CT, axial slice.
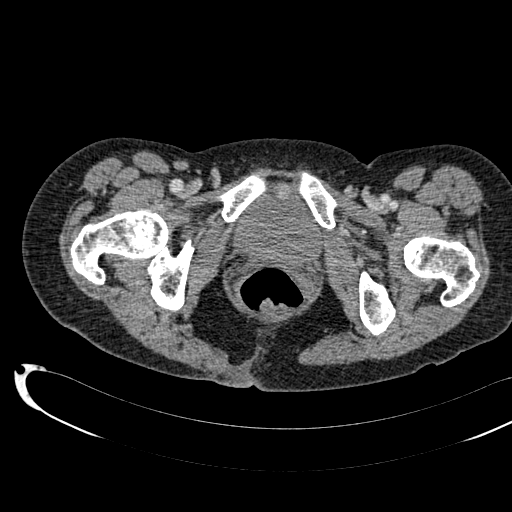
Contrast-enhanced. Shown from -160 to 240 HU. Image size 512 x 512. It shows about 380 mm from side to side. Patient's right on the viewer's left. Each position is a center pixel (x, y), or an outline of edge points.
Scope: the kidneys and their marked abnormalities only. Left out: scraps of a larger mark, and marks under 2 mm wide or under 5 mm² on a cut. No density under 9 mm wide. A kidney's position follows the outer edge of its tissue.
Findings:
The slice lies below the level of the kidneys, by about 22 cm; no kidney tissue is cut.